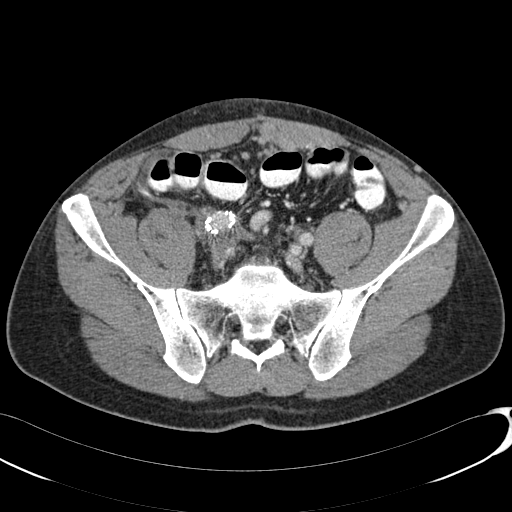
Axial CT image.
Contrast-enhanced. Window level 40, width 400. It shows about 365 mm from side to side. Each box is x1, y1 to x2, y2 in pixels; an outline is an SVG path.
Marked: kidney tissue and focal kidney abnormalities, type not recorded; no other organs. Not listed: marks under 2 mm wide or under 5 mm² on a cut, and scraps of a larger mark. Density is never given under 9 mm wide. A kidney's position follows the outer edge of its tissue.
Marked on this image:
No kidney is on this slice, which lies roughly 9 cm below the level of the kidneys.